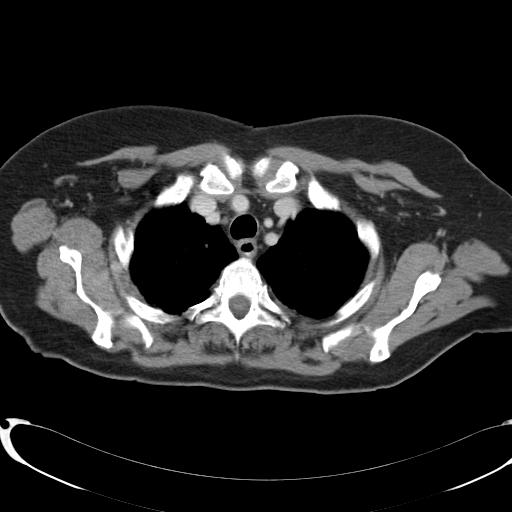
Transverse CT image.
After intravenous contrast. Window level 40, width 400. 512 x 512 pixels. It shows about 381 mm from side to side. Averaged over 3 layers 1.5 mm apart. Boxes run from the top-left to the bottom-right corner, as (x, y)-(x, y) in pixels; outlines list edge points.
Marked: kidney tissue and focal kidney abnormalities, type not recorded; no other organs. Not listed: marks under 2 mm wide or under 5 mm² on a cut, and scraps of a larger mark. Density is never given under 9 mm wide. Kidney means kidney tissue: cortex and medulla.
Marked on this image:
This slice is roughly 22 cm above the level of the kidneys and shows no kidney.